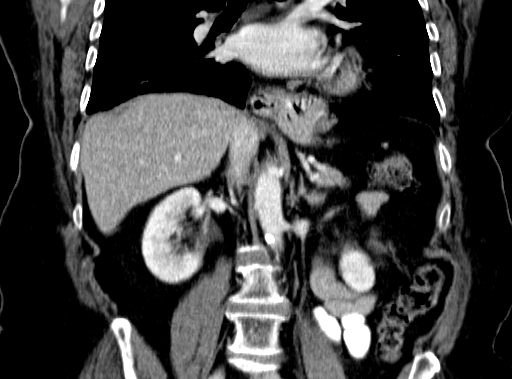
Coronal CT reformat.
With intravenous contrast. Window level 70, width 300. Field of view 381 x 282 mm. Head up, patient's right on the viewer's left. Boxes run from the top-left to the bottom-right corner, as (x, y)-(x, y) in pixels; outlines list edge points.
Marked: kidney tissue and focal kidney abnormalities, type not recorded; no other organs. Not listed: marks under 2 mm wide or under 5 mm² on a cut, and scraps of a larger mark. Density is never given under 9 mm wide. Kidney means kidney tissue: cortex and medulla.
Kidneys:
The right renal parenchyma is at (140, 185)-(207, 284). Left kidney (338, 247)-(377, 294).
No focal abnormality is marked in either kidney on this image.